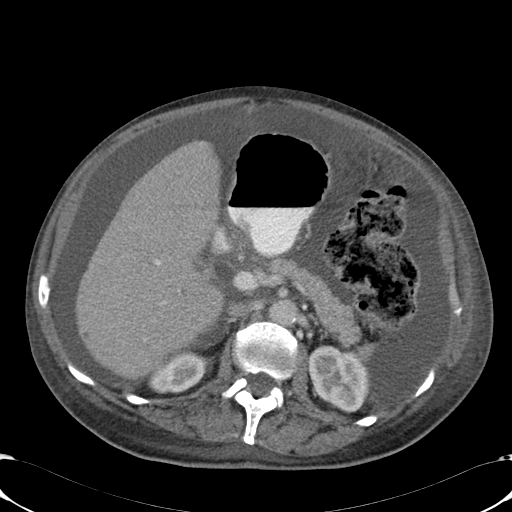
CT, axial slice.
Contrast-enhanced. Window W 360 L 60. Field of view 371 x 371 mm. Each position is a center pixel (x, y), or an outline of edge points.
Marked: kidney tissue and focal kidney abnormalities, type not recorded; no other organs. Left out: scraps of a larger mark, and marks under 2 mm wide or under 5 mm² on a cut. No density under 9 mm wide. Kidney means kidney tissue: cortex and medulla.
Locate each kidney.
Right kidney tissue: outline (185, 353) (203, 357) (206, 360) (206, 371) (204, 372) (204, 375) (201, 378) (201, 380) (192, 388) (187, 389) (186, 391) (183, 391) (181, 393) (157, 393) (153, 391) (150, 388) (150, 380) (152, 379) (153, 374) (159, 368) (165, 366) (174, 357) (184, 355), cut through its upper pole. Left kidney tissue: outline (321, 347) (334, 347) (342, 352) (351, 354) (365, 366) (367, 372) (366, 396) (361, 406) (356, 411) (345, 412) (330, 404) (323, 398) (314, 386) (309, 368) (310, 355) (312, 355) (316, 349); the slice crosses its upper pole.
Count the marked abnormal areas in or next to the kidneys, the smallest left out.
None.
No focal abnormality is marked in either kidney on this image.